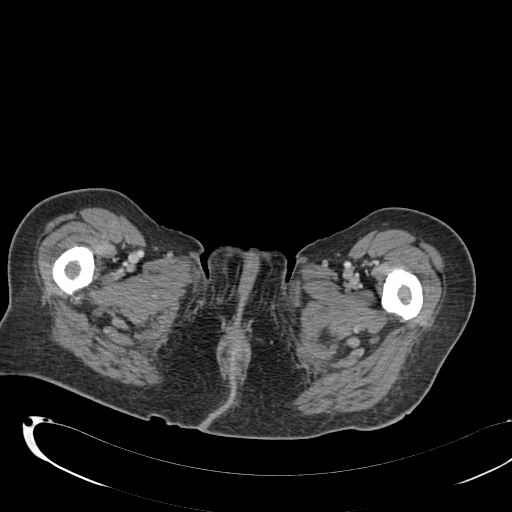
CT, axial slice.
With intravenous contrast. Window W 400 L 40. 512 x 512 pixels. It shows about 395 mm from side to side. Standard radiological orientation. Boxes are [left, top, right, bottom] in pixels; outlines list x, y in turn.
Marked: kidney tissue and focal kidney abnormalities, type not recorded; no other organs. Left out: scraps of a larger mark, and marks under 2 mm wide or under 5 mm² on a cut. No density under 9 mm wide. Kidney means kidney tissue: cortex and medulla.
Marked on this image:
The slice lies below the level of the kidneys, by about 21 cm; no kidney tissue is cut.